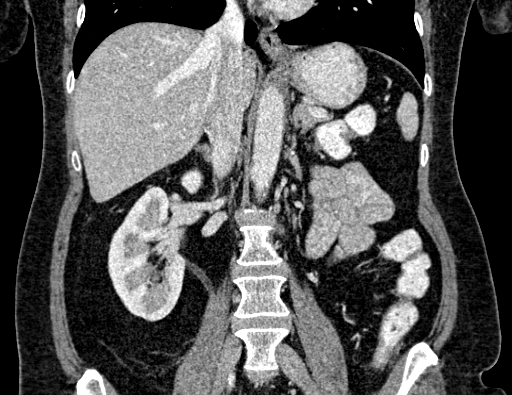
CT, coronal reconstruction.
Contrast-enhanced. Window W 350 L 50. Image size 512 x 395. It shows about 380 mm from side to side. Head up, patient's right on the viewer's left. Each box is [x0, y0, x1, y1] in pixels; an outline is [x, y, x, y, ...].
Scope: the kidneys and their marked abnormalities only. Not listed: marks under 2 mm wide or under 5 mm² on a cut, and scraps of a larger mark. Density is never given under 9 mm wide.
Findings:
Right kidney tissue: in two parts, outline [153, 186, 160, 187, 166, 193, 166, 196, 168, 198, 169, 210, 167, 212, 165, 227, 160, 235, 150, 245, 146, 253, 148, 258, 146, 262, 149, 265, 150, 277, 152, 283, 148, 287, 151, 289, 156, 286, 159, 286, 162, 283, 167, 271, 167, 265, 169, 262, 169, 252, 179, 253, 184, 257, 185, 274, 183, 277, 183, 289, 179, 295, 174, 308, 167, 316, 159, 321, 149, 322, 134, 316, 126, 308, 120, 297, 114, 290, 113, 284, 110, 280, 108, 273, 107, 253, 111, 247, 115, 231, 125, 218, 128, 211, 135, 204, 135, 202, 141, 194, 147, 188] and outline [193, 167, 198, 167, 203, 172, 204, 186, 195, 192, 188, 193, 184, 187, 181, 185, 181, 177, 188, 170, 190, 170]. The left kidney is not seen on this cut.
The right kidney shows no marked focal lesion here.